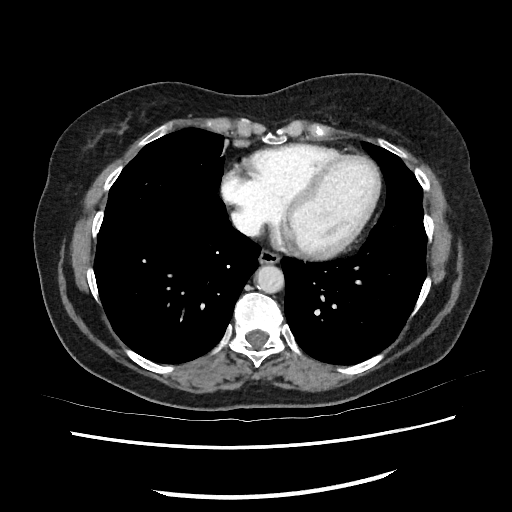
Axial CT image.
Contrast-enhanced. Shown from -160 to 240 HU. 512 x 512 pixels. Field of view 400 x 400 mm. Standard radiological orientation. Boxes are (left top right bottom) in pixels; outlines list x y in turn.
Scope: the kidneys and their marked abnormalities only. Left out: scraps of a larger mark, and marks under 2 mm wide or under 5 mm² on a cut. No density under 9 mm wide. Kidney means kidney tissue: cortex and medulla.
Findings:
The slice lies above the level of the kidneys, by roughly 6 cm; no kidney tissue is cut.